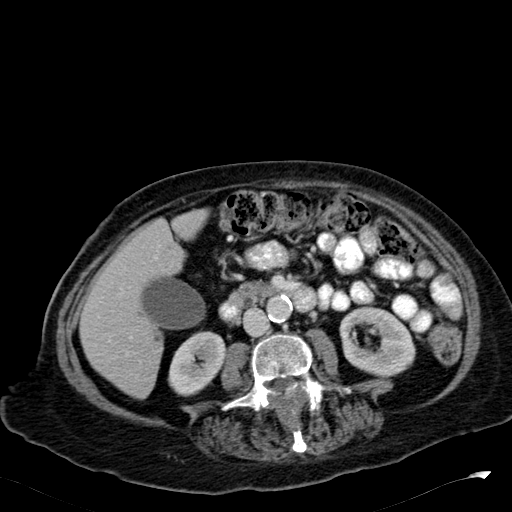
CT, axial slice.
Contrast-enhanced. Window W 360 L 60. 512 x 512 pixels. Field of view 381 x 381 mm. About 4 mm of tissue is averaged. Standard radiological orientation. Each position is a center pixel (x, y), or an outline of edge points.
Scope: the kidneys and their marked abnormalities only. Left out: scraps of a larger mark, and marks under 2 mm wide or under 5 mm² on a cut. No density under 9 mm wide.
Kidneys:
Right kidney tissue: outline (202, 332) (213, 332) (220, 335) (223, 338) (226, 347) (224, 362) (212, 381) (199, 393) (190, 396) (179, 395) (174, 392) (169, 384) (169, 370) (172, 359) (176, 351) (186, 339) (197, 333); the slice crosses its lower pole. Left kidney tissue: outline (366, 308) (377, 308) (386, 311) (393, 315) (408, 330) (414, 344) (415, 354) (412, 363) (401, 373) (388, 376) (375, 375) (360, 370) (345, 356) (345, 351) (343, 347) (344, 343) (340, 334) (340, 326) (345, 317) (349, 314) (356, 310).
No lesion is recorded in the left kidney on this cut.